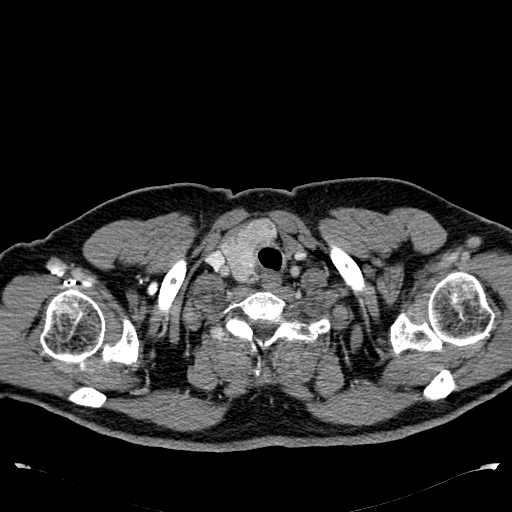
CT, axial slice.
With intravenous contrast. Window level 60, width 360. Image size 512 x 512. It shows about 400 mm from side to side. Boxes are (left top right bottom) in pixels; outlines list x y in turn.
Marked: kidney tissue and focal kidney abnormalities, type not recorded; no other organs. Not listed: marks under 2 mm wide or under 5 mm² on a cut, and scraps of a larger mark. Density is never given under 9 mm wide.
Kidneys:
The slice lies above the level of the kidneys, by roughly 29 cm; no kidney tissue is cut.